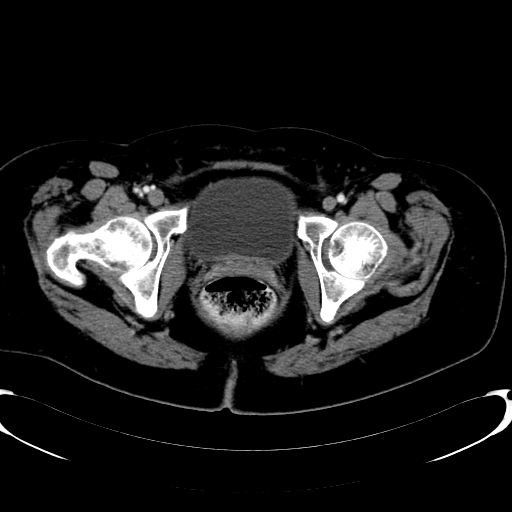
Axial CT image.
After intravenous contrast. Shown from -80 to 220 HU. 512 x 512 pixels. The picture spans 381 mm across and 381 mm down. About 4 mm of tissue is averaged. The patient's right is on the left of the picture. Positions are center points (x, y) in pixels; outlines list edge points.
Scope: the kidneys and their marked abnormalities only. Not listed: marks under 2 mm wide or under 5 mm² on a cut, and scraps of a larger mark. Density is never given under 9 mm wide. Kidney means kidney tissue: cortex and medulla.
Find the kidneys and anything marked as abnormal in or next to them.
No kidney is on this slice, which lies roughly 17 cm below the level of the kidneys.